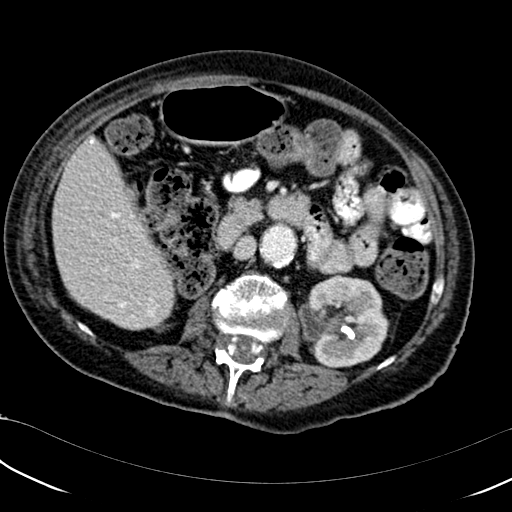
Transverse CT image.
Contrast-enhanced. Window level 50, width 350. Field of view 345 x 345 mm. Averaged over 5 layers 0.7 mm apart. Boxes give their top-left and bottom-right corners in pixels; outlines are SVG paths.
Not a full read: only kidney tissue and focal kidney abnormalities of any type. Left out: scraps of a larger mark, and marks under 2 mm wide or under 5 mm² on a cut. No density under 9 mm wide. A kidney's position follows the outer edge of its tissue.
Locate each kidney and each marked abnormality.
The right renal fossa holds no kidney. Left kidney tissue: outline M336 276L356 278L369 282L375 288L381 298L383 312L389 323L386 340L384 341L377 355L370 361L349 367H326L318 361L315 356L314 348L316 341L327 333H333L342 339H352L354 337V327L344 322V318L349 311V310L345 307V304H326L324 306L325 307L313 308L310 302V297L314 287L329 279L330 277Z.
The left kidney shows no marked focal lesion here.